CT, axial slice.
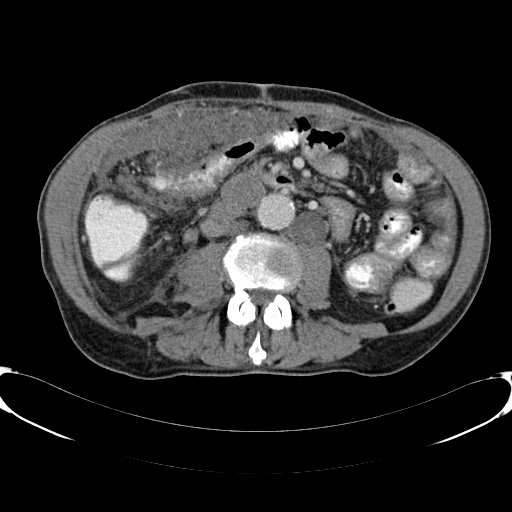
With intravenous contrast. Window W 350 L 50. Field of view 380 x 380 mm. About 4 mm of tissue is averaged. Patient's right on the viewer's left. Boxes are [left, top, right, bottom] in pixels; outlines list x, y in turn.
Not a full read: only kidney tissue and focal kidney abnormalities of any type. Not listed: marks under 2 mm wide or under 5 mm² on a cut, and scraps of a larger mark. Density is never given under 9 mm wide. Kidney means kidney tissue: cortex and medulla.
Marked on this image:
The slice lies below the level of the kidneys, by less than 3 cm; no kidney tissue is cut.